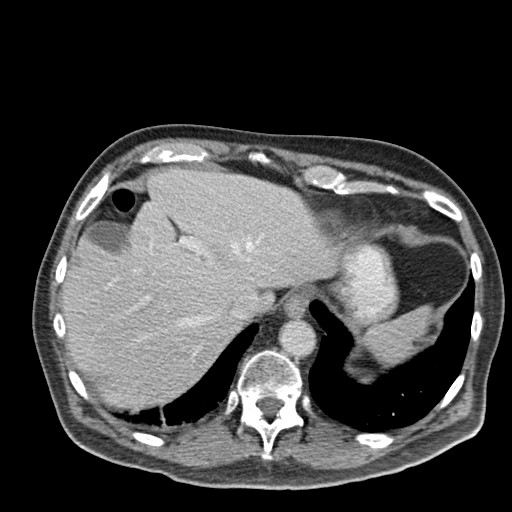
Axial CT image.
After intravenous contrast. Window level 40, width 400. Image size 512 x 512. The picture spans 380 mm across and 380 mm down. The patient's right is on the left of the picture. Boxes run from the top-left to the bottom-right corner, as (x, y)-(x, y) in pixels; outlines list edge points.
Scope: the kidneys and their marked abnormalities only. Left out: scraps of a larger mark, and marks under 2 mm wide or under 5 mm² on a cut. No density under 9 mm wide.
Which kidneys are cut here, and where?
No kidney is on this slice, which lies roughly 4 cm above the level of the kidney.
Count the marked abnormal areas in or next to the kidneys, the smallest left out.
None.